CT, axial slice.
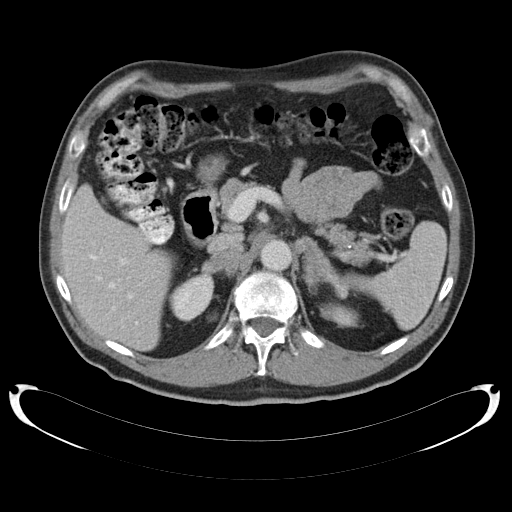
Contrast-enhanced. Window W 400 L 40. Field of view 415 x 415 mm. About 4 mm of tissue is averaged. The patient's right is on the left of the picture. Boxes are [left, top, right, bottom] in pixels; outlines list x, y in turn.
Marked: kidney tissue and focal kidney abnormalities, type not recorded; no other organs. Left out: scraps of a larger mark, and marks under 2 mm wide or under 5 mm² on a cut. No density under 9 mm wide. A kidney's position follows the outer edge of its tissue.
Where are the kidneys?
Right kidney tissue: outline [199, 276, 209, 276, 213, 281, 214, 289, 212, 291, 212, 297, 209, 305, 205, 308, 204, 311, 198, 313, 194, 317, 180, 318, 176, 315, 174, 310, 175, 291, 191, 279, 198, 278]; the slice crosses its upper pole. Left kidney tissue: outline [331, 307, 342, 307, 345, 308, 346, 310, 354, 313, 355, 323, 352, 326, 344, 326, 343, 324, 334, 321, 331, 314, 329, 313, 329, 308]; the slice crosses its upper pole.
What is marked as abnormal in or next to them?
No focal abnormality is marked in either kidney on this image.